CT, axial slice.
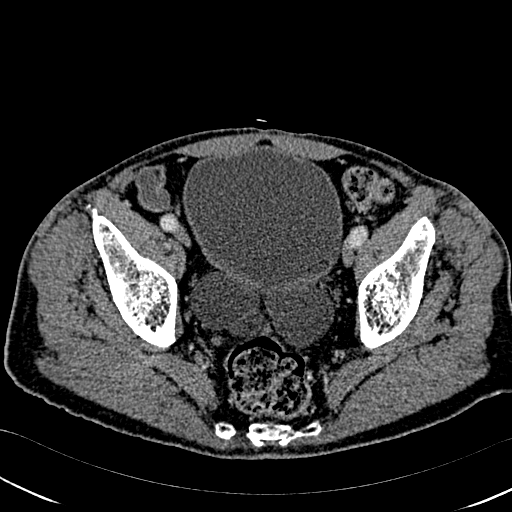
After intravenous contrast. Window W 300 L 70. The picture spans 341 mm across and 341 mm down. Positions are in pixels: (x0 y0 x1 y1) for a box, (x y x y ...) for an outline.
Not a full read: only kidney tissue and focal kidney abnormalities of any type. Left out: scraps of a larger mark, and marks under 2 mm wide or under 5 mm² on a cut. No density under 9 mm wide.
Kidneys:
The slice lies below the level of the kidneys, by roughly 14 cm; no kidney tissue is cut.